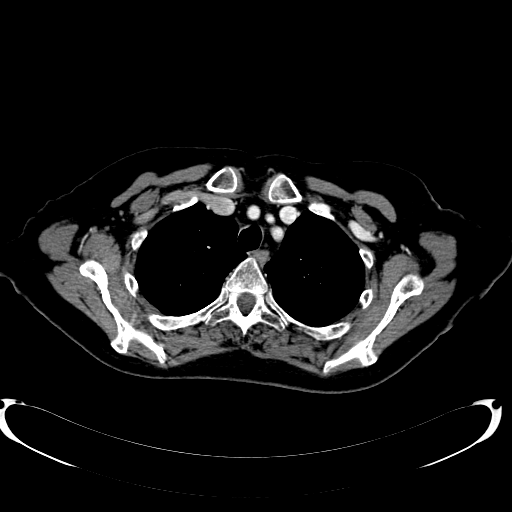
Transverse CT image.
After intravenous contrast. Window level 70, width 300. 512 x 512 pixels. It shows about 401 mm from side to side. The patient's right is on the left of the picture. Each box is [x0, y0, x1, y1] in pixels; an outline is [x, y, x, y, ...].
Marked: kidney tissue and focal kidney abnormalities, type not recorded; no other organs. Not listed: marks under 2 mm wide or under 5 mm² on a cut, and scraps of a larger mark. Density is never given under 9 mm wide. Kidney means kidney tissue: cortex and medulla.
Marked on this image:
This slice is roughly 20 cm above the level of the kidneys and shows no kidney.